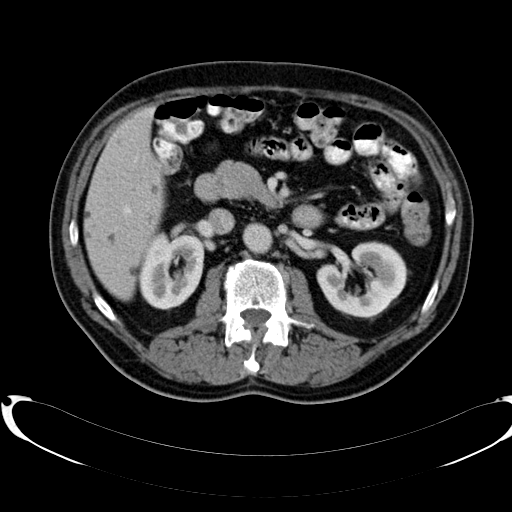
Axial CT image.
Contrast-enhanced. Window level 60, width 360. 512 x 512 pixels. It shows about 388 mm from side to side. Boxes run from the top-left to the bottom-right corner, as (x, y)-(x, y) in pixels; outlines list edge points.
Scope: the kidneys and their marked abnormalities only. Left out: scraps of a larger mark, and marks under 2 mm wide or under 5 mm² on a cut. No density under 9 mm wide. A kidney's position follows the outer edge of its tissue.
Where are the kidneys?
The right renal parenchyma is at (138, 232)-(207, 311). Left kidney tissue: (315, 241)-(408, 320).
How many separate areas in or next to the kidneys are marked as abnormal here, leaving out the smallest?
None to list on this cut.
The right kidney shows no marked focal lesion here.